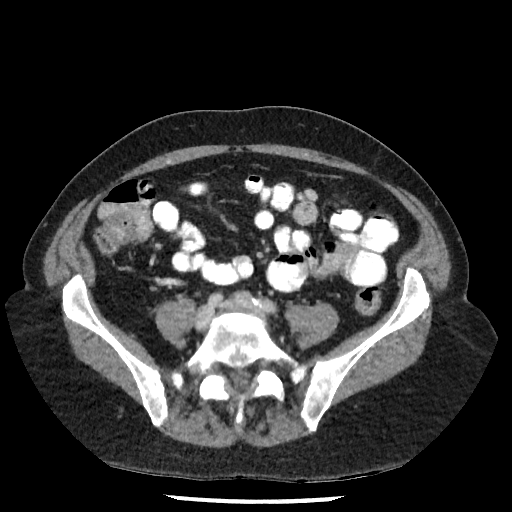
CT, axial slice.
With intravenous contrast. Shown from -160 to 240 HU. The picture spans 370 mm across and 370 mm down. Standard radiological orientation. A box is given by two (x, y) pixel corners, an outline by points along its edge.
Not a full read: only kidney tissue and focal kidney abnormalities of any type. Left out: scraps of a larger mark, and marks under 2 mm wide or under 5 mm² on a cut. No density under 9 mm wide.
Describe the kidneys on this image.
The slice lies below the level of the kidneys, by roughly 3 cm; no kidney tissue is cut.